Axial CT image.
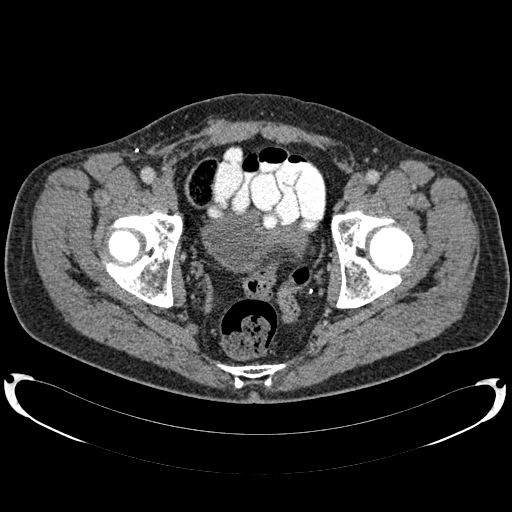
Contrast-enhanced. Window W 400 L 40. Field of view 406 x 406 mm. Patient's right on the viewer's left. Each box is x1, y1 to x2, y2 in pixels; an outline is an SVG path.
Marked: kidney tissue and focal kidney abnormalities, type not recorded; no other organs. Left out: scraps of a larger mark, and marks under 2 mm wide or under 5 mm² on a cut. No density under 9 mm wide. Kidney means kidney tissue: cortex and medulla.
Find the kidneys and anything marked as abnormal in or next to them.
This slice is roughly 16 cm below the level of the kidneys and shows no kidney.